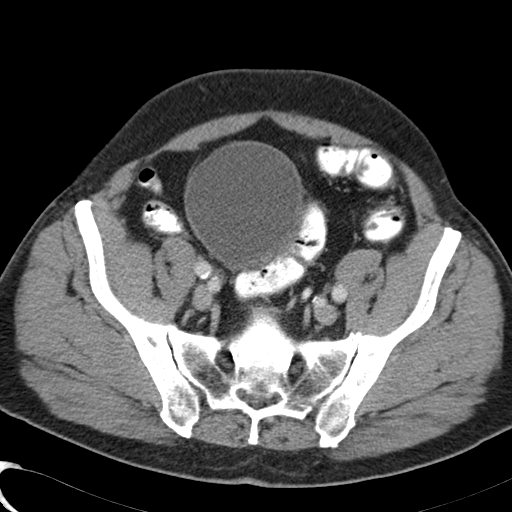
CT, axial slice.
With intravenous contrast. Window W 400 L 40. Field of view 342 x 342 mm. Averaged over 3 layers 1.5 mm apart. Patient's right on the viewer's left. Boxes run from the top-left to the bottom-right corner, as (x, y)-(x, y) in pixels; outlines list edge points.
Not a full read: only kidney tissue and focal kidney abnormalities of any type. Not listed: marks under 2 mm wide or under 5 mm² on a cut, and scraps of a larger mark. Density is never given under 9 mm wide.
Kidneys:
No kidney is on this slice, which lies roughly 7 cm below the level of the kidneys.